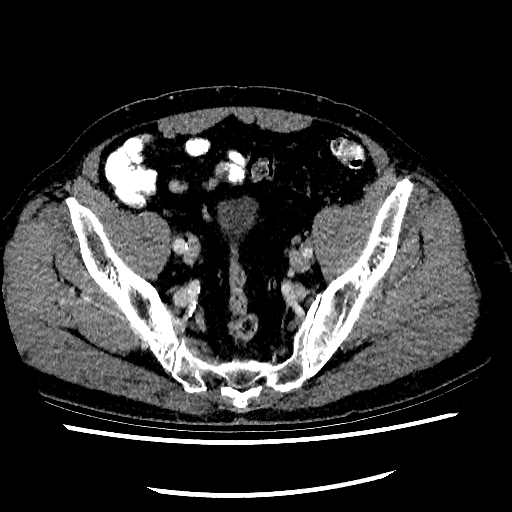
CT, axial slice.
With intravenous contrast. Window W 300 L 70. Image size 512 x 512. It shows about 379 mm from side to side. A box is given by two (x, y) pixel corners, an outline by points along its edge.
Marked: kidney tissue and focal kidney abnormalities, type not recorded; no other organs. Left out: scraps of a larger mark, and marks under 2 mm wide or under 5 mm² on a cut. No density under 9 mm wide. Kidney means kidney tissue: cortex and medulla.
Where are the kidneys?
This slice is roughly 12 cm below the level of the kidneys and shows no kidney.
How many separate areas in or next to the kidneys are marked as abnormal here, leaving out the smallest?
None.